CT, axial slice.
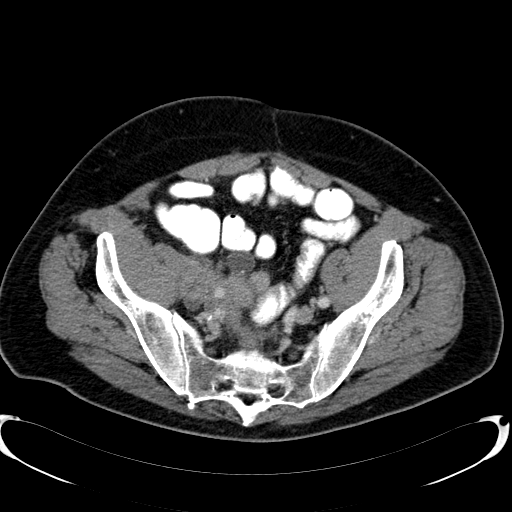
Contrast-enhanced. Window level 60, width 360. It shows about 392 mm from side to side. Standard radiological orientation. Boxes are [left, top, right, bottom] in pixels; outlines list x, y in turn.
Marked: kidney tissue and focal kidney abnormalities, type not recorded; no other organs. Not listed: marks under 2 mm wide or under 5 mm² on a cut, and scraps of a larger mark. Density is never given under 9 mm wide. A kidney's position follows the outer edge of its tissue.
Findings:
No kidney is on this slice, which lies about 8 cm below the level of the kidneys.